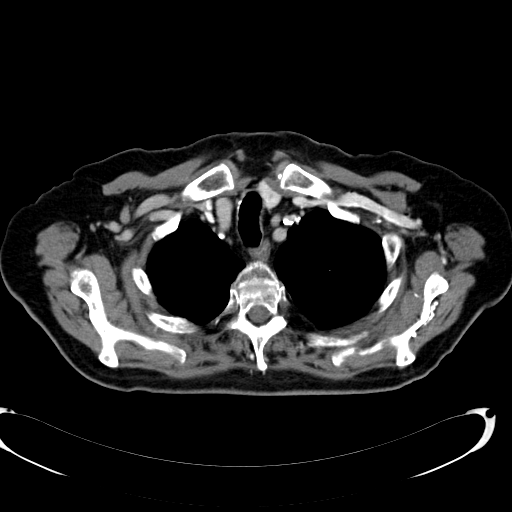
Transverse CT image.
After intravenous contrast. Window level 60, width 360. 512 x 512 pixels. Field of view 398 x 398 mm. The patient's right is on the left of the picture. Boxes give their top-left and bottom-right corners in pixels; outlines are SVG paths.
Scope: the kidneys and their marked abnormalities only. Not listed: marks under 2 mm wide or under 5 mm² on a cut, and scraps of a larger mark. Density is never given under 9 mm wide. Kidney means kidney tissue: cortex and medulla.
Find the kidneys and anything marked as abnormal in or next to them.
The slice lies above the level of the kidneys, by about 23 cm; no kidney tissue is cut.